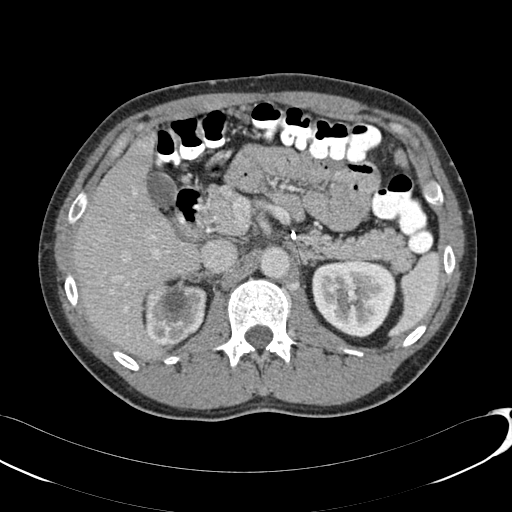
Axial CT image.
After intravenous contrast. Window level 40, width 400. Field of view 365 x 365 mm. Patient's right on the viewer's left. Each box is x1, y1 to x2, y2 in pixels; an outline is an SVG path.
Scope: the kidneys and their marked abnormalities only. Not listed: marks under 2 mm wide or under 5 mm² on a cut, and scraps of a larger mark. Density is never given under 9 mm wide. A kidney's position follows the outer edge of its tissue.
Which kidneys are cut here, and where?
Right kidney tissue: outline M160 285L167 289V294L164 299V303L172 311H177L183 305V291L186 288H198L206 293L203 320L194 331L174 345L156 342L149 333L147 326V299L152 288Z; the slice crosses its upper pole. Left kidney tissue: outline M352 261H363L369 262L370 264L380 265L381 267L387 269L390 272V274L394 278V282L396 283V293L394 294L393 303L391 304L389 313L387 314L383 323L372 334L367 335L366 337H356L355 335H349L335 328L329 321L325 320L323 315L318 310L316 301L314 299L313 279L314 272L318 268L322 267L323 265L344 264L345 262Z, at the level of its upper pole.
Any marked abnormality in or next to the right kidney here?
No. No focal abnormality is marked in the right kidney on this image.
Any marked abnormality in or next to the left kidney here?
No. No abnormality is recorded in the left kidney on this cut.